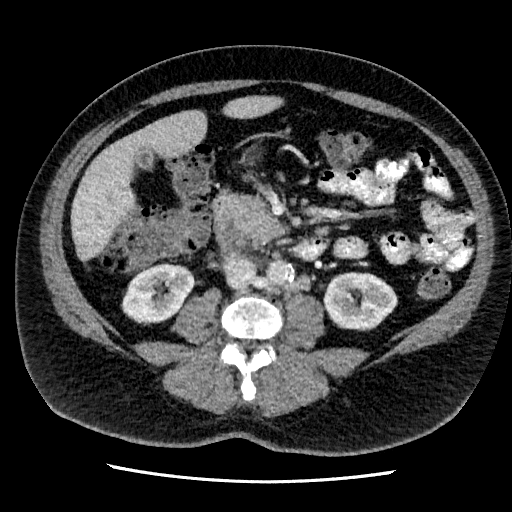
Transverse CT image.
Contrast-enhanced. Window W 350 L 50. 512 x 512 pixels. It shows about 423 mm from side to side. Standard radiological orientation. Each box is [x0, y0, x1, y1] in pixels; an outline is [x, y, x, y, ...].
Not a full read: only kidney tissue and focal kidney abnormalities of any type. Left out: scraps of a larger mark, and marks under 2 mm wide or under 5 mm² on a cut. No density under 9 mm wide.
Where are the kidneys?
Right kidney tissue: [122, 263, 196, 324]. The left renal parenchyma is at [322, 271, 400, 332].
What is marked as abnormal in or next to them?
No focal abnormality is marked in either kidney on this image.